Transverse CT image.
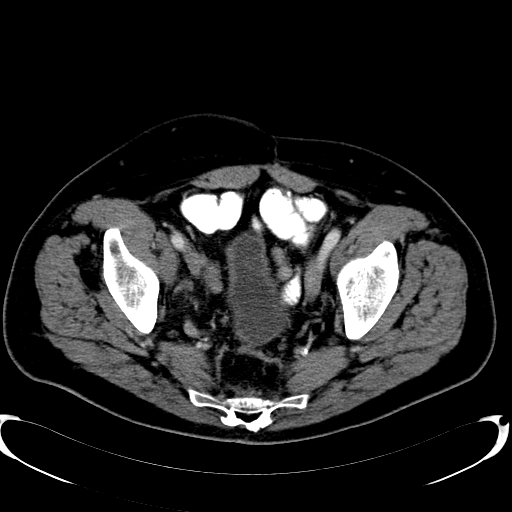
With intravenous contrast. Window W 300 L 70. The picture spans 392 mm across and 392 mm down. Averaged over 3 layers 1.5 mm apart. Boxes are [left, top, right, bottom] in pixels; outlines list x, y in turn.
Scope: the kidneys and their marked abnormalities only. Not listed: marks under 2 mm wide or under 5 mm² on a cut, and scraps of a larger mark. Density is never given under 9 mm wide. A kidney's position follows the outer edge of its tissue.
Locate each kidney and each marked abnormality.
This slice is roughly 11 cm below the level of the kidneys and shows no kidney.